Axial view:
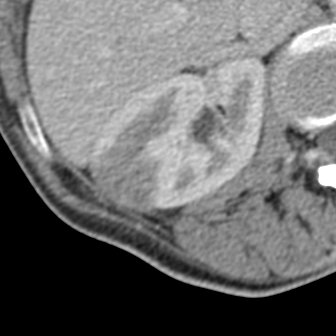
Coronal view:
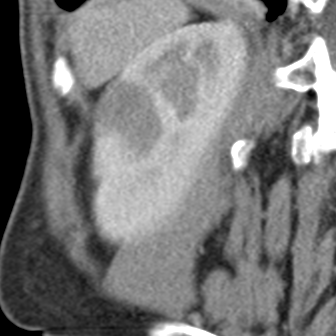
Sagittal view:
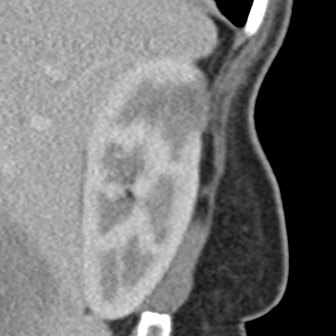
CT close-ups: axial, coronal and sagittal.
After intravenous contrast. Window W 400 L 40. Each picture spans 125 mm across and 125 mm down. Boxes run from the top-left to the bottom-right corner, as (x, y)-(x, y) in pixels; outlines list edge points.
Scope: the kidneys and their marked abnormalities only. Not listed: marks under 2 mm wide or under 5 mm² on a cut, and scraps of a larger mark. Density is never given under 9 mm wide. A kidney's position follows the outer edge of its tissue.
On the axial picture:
Right kidney tissue: outline (232, 57) (256, 58) (263, 65) (264, 116) (263, 123) (260, 126) (260, 133) (258, 135) (255, 152) (250, 162) (245, 165) (240, 174) (226, 186) (206, 198) (201, 198) (187, 203) (184, 206) (178, 208) (162, 208) (157, 210) (156, 202) (160, 164) (156, 160) (145, 157) (131, 157) (128, 159) (115, 159) (95, 164) (97, 149) (105, 125) (108, 120) (133, 95) (144, 90) (149, 85) (155, 84) (159, 79) (170, 77) (172, 75) (206, 75) (228, 58).
| Finding and side | Description | Size on this cut | Attenuation | Position |
|---|---|---|---|---|
| focal lesion, right kidney | posterolateral part | 2.8 x 2.3 cm | average density 55 HU, lower than the kidney tissue beside it (about 130 HU) | (88, 155)-(162, 214) |
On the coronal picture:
Right kidney tissue: outline (227, 18) (235, 20) (242, 29) (245, 40) (245, 68) (241, 89) (230, 110) (226, 128) (217, 147) (198, 176) (186, 204) (178, 212) (170, 214) (145, 236) (133, 244) (121, 244) (111, 241) (101, 231) (96, 220) (94, 136) (105, 131) (114, 131) (135, 145) (139, 147) (145, 147) (155, 142) (164, 130) (159, 122) (158, 110) (151, 95) (140, 84) (119, 82) (118, 77) (121, 70) (128, 62) (133, 60) (151, 43) (167, 34) (184, 28) (190, 24) (217, 23).
| Finding and side | Description | Size on this cut | Attenuation | Position |
|---|---|---|---|---|
| focal lesion, right kidney | lateral mid portion | 2.8 x 2.3 cm | - | (90, 80)-(166, 149) |
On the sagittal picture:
Right kidney tissue: outline (160, 58) (179, 58) (192, 63) (199, 70) (199, 75) (190, 82) (165, 85) (159, 90) (153, 92) (151, 97) (158, 115) (147, 117) (145, 119) (151, 127) (158, 128) (165, 136) (170, 143) (172, 155) (173, 155) (175, 149) (186, 140) (188, 134) (203, 131) (200, 161) (198, 166) (198, 191) (195, 197) (190, 227) (187, 230) (186, 236) (180, 246) (178, 255) (159, 280) (159, 284) (154, 292) (145, 302) (128, 316) (122, 318) (107, 318) (97, 314) (87, 300) (83, 278) (85, 191) (91, 129) (95, 112) (99, 104) (111, 90) (115, 82) (127, 73) (134, 65) (144, 61).
| Finding and side | Description | Size on this cut | Attenuation | Position |
|---|---|---|---|---|
| focal lesion, right kidney | posterior part | 3.2 x 2.4 cm | - | outline (196, 76) (203, 76) (207, 81) (205, 90) (209, 94) (208, 108) (212, 116) (207, 122) (207, 127) (205, 129) (187, 136) (186, 141) (176, 149) (172, 157) (169, 143) (160, 134) (158, 129) (149, 127) (145, 121) (146, 117) (155, 116) (158, 113) (151, 98) (151, 93) (163, 85) (189, 82) |
Axial (88, 155)-(162, 214), coronal (90, 80)-(166, 149) and sagittal (143, 74)-(214, 159) show the same focal lesion: right kidney, posterolateral mid portion, 27 x 25 x 30 mm (transverse x AP x craniocaudal).